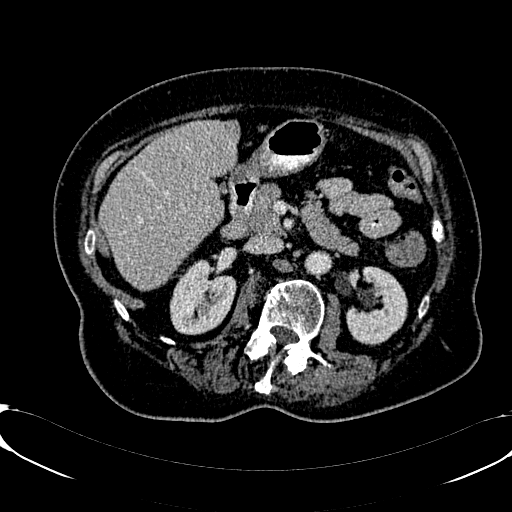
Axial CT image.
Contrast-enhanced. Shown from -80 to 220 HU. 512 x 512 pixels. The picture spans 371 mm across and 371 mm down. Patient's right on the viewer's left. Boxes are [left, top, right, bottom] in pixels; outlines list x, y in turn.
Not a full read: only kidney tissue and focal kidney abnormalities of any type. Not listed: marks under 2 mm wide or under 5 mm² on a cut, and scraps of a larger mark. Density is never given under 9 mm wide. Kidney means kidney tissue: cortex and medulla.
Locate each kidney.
Right kidney [169, 258, 239, 337]; the slice crosses its upper pole. Left kidney [344, 264, 411, 347], cut through its mid portion.
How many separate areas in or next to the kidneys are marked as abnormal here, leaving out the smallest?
None to list on this cut.
No focal lesion is recorded in the left kidney on this cut.